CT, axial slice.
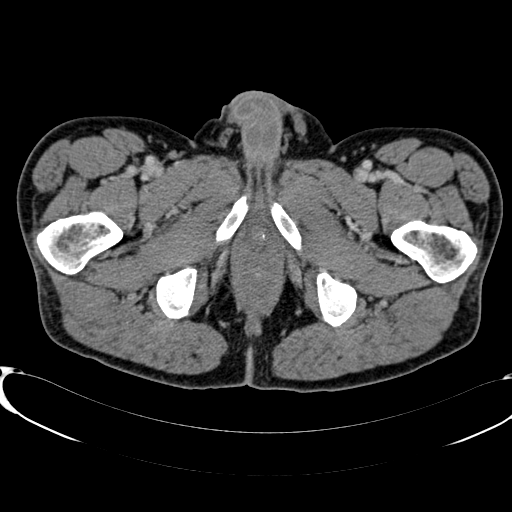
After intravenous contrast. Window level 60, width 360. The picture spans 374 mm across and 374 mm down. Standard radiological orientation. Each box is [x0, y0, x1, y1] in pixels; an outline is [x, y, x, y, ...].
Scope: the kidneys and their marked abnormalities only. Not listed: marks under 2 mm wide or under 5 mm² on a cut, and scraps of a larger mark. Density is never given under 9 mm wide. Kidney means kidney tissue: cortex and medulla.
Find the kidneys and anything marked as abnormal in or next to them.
This slice is roughly 24 cm below the level of the kidneys and shows no kidney.